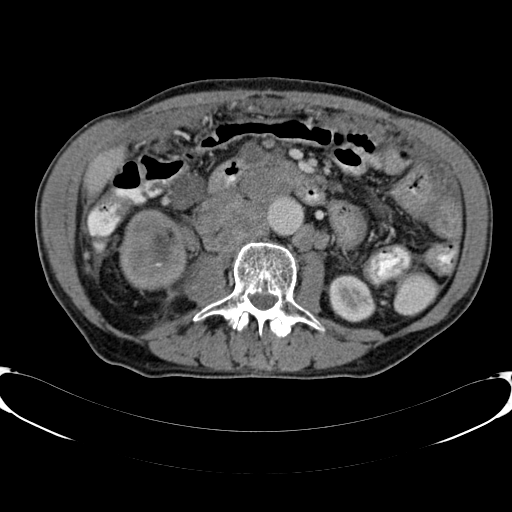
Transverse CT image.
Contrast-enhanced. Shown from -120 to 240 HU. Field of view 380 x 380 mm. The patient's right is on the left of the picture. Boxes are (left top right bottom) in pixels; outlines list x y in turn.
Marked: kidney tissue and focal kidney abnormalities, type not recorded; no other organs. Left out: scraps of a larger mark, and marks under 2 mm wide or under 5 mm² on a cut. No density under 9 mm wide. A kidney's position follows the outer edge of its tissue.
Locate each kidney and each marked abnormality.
The right renal parenchyma is at (119 207 188 290). Left kidney tissue: (327 273 377 324), cut through its lower pole.
No focal abnormality is marked in the right kidney on this image.